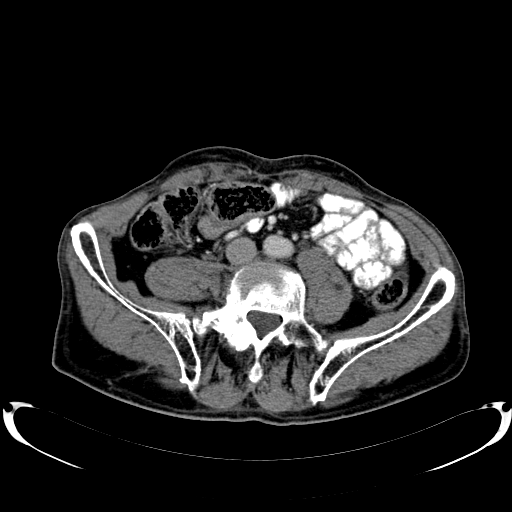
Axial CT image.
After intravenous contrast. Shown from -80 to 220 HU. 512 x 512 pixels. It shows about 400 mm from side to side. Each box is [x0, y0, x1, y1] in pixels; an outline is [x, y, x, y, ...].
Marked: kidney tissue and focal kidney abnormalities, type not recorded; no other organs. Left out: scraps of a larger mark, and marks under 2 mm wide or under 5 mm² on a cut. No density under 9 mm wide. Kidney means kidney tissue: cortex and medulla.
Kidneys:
The slice lies below the level of the kidneys, by roughly 3 cm; no kidney tissue is cut.